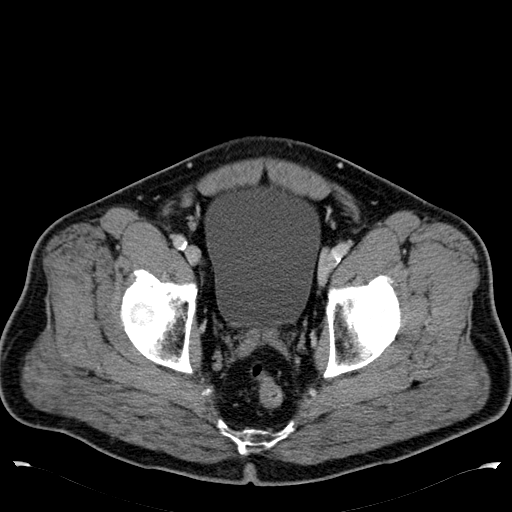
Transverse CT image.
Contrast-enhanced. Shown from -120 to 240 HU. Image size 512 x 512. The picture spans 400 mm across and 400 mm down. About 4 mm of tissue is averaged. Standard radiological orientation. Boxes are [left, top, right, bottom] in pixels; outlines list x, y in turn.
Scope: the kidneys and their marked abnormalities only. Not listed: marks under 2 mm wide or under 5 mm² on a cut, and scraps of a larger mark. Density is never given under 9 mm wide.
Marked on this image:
The slice lies below the level of the kidneys, by about 16 cm; no kidney tissue is cut.